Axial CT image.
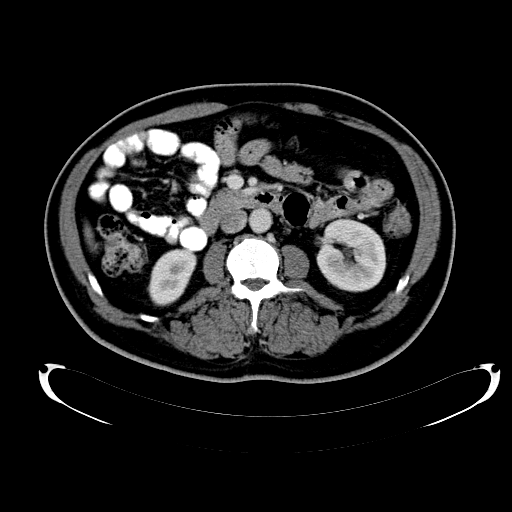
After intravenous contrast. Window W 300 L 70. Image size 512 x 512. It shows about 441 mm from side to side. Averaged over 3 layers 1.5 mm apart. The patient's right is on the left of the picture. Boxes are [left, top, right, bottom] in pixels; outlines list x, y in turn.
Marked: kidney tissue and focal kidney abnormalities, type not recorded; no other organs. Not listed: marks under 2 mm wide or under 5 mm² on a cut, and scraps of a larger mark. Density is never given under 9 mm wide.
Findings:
The right renal parenchyma is at [147, 248, 198, 306], cut through its lower third. Left kidney [315, 217, 388, 293], cut through its middle third.
No lesion is recorded in either kidney on this cut.